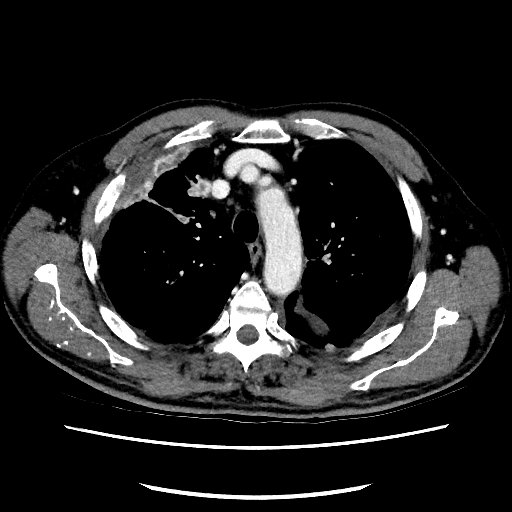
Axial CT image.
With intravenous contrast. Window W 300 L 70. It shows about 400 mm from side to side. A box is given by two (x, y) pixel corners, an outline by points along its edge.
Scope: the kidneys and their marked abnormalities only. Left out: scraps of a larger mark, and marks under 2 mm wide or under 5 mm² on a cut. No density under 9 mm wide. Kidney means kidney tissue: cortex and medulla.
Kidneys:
This slice is about 18 cm above the level of the kidneys and shows no kidney.